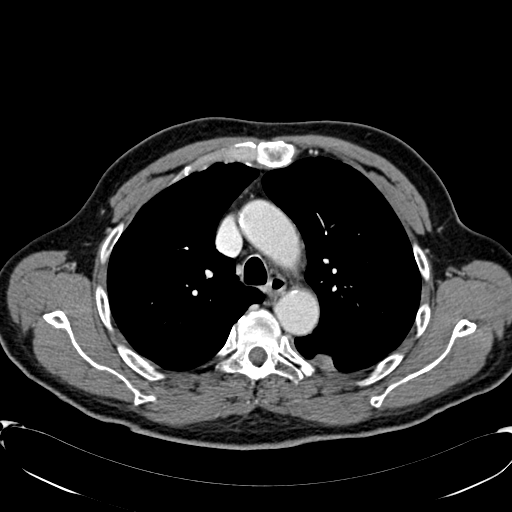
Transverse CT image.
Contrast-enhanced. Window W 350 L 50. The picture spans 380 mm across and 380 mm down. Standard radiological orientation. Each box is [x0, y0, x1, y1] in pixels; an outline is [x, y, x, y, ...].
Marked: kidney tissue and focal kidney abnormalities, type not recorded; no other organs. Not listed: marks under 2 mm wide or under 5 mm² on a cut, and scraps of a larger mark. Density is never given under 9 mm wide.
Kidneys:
No kidney is on this slice, which lies about 19 cm above the level of the kidney.